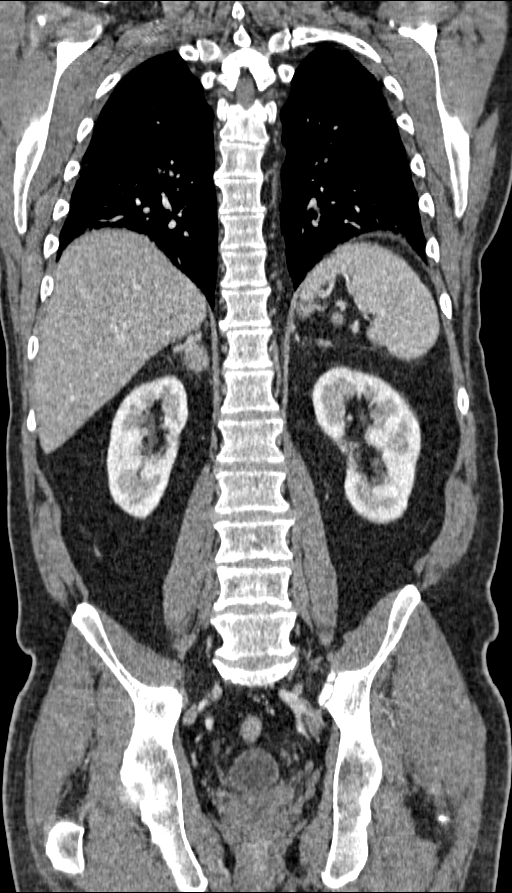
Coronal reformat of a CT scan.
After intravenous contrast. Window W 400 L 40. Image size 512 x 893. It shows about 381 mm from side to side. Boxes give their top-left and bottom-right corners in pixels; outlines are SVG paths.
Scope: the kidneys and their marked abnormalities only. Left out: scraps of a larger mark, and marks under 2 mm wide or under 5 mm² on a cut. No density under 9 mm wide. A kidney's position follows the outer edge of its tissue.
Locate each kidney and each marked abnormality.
Right kidney x1=105 y1=375 x2=190 y2=520. The left renal parenchyma is at x1=311 y1=365 x2=423 y2=526.
No abnormality is recorded in either kidney on this cut.